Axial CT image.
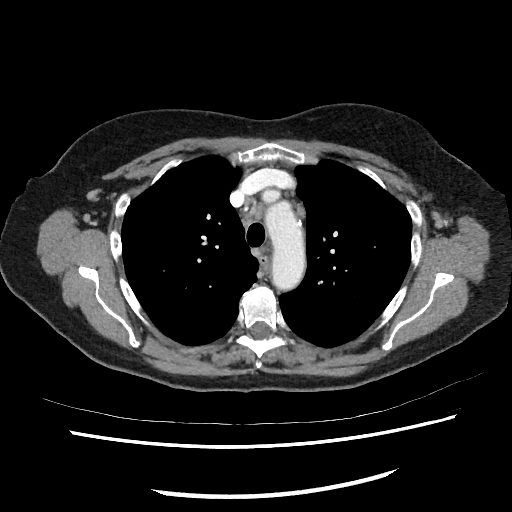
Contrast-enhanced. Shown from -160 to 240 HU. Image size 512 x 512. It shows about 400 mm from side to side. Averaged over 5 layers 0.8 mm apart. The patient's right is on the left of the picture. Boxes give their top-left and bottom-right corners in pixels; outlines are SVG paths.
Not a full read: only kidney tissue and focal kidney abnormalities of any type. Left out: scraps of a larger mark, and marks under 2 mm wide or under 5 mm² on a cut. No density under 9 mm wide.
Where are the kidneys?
No kidney is on this slice, which lies about 17 cm above the level of the kidneys.
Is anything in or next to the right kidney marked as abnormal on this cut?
No.
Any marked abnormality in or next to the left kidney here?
No.